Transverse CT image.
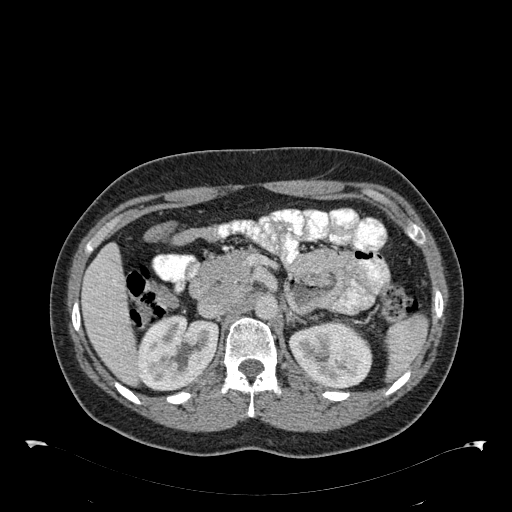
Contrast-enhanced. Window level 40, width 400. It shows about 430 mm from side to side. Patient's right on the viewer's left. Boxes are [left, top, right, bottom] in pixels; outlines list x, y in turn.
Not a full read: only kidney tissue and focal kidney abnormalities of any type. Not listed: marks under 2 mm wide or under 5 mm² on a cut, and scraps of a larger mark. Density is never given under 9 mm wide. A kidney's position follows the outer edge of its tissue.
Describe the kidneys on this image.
Right kidney [136, 315, 221, 392]. Left kidney [287, 322, 373, 390]; the slice crosses its upper pole.
No focal abnormality is marked in either kidney on this image.